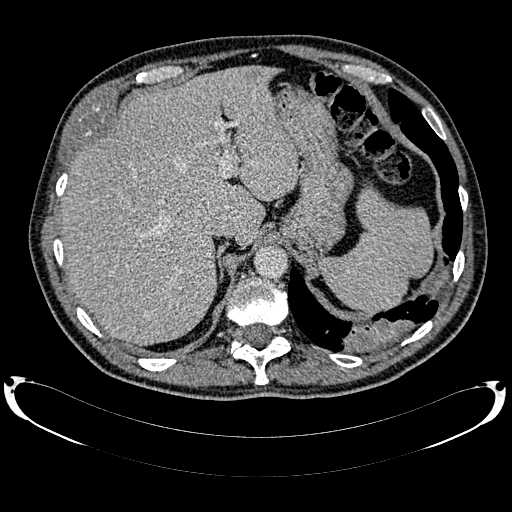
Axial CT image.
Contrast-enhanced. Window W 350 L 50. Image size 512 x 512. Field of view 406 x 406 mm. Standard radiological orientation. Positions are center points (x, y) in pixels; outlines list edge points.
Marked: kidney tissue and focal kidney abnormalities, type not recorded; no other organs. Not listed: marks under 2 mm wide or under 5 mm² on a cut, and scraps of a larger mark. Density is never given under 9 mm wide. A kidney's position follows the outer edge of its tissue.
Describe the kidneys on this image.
This slice is less than 3 cm above the level of the kidneys and shows no kidney.